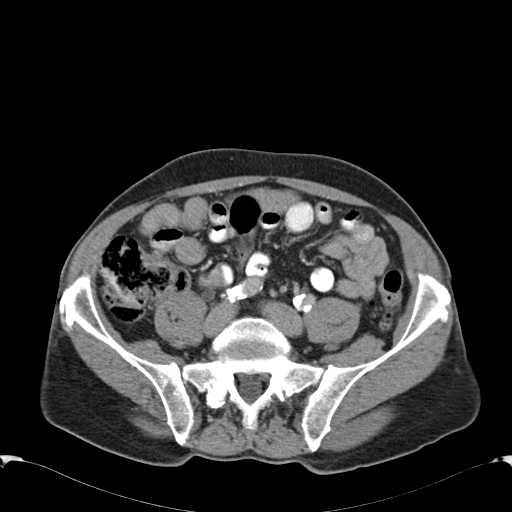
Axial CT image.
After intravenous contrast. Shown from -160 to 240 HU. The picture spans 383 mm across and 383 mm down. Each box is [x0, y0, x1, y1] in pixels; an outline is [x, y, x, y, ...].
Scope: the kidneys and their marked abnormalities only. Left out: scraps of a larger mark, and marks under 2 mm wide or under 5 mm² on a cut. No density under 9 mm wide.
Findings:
The slice lies below the level of the kidneys, by about 6 cm; no kidney tissue is cut.